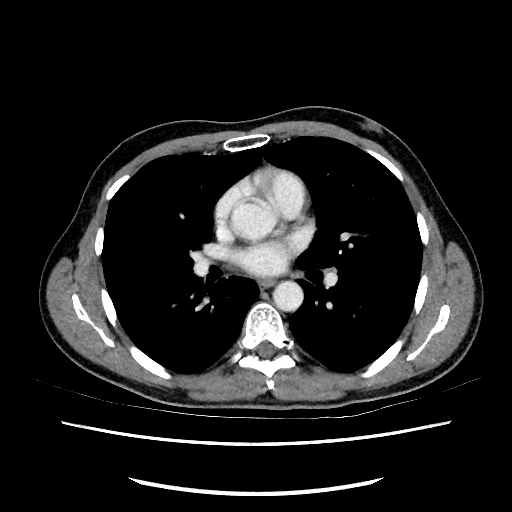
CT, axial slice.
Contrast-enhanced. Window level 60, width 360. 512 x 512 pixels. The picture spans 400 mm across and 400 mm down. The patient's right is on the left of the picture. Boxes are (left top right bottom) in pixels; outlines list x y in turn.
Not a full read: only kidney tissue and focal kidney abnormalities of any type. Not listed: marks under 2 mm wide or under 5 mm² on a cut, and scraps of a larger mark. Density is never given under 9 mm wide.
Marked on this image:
No kidney is on this slice, which lies about 15 cm above the level of the kidneys.